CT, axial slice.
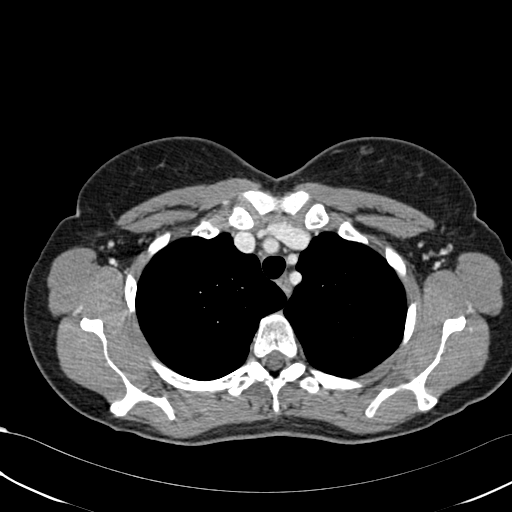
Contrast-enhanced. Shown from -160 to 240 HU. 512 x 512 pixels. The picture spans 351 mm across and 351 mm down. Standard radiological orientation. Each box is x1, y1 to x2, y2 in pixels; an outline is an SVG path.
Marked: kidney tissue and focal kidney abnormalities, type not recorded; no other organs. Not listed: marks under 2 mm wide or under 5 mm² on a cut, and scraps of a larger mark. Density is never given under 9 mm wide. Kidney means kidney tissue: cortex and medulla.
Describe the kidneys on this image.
The slice lies above the level of the kidneys, by about 19 cm; no kidney tissue is cut.